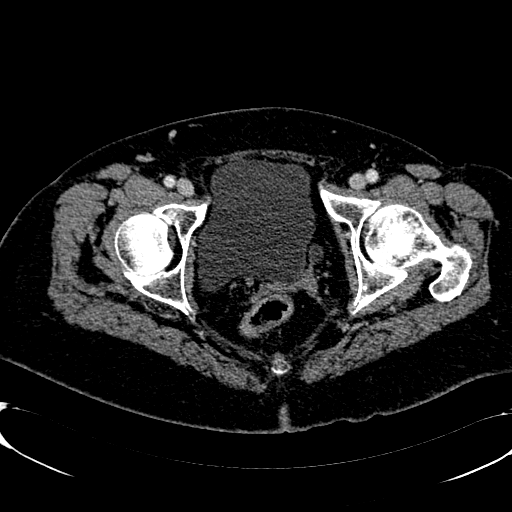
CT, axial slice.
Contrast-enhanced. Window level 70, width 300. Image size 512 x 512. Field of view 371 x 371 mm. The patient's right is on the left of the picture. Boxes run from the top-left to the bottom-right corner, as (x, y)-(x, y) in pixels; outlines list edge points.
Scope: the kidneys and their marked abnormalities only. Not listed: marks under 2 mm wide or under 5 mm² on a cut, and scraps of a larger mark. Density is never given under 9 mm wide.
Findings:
This slice is about 16 cm below the level of the kidneys and shows no kidney.